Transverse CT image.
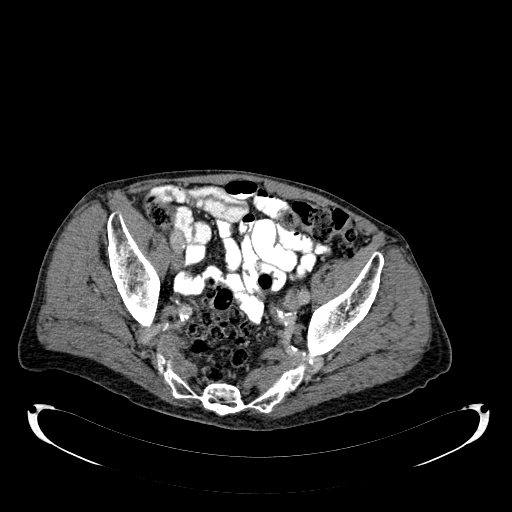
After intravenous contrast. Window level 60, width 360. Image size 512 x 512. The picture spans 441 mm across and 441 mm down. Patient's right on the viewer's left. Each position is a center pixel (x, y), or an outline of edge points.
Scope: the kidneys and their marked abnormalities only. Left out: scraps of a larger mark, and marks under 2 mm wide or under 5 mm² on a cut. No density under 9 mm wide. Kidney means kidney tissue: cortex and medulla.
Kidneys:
The slice lies below the level of the kidneys, by about 7 cm; no kidney tissue is cut.